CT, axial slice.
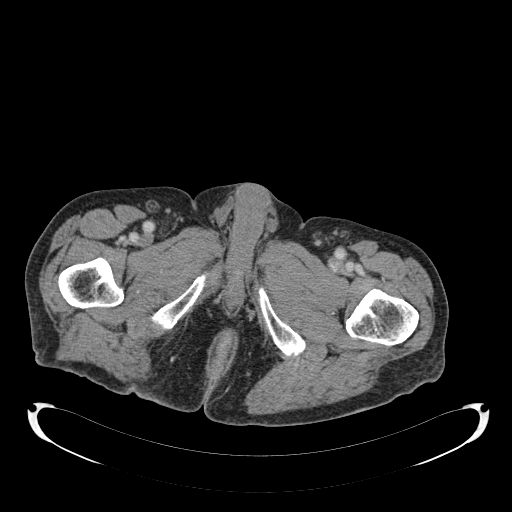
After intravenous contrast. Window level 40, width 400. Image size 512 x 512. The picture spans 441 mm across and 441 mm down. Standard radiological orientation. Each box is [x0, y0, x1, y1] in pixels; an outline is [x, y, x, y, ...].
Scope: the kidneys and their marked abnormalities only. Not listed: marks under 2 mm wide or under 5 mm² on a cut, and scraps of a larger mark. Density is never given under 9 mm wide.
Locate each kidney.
No kidney is on this slice, which lies about 19 cm below the level of the kidneys.
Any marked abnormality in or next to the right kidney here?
No.
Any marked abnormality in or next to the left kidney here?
No.